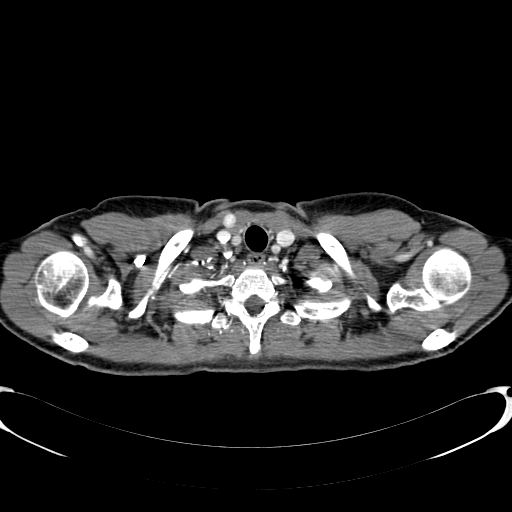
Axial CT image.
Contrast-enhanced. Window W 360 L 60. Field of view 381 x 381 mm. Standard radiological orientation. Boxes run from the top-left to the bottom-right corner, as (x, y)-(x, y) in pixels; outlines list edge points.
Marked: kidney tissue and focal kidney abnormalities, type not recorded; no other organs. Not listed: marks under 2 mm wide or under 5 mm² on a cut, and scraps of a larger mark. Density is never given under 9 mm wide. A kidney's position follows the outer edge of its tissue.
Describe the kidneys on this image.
This slice is about 25 cm above the level of the kidneys and shows no kidney.